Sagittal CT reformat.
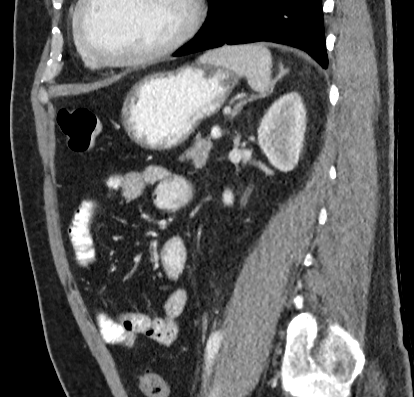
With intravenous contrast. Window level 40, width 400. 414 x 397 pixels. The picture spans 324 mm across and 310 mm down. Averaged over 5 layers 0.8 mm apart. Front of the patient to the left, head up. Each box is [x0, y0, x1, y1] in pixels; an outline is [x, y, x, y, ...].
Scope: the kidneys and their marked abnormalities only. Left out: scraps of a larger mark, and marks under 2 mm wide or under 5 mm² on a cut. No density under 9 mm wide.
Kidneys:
Left kidney tissue: [257, 91, 307, 173].
No lesion is recorded in the left kidney on this cut.